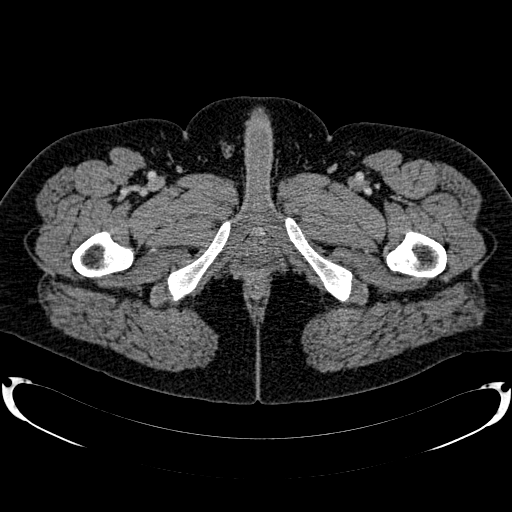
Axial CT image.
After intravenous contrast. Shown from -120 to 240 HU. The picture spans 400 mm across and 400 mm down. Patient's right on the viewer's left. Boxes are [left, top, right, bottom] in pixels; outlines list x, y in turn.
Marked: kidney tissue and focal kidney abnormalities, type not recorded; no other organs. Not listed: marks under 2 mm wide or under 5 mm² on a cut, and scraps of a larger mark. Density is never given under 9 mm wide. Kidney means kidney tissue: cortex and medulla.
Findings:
The slice lies below the level of the kidneys, by about 25 cm; no kidney tissue is cut.